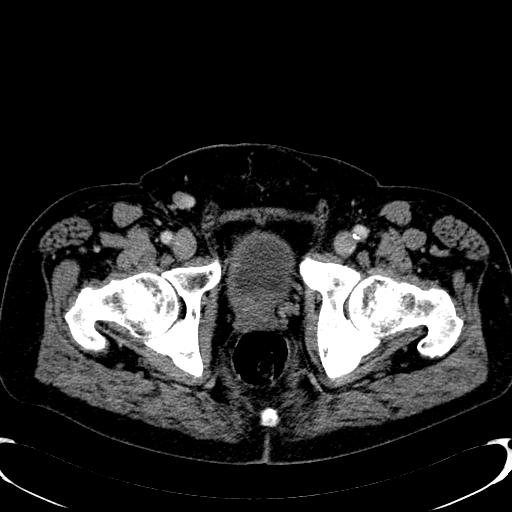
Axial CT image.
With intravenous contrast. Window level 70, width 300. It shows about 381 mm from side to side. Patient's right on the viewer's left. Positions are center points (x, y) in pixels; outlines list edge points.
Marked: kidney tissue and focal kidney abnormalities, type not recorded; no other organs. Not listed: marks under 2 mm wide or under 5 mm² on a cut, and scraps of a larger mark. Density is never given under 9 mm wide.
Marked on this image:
No kidney is on this slice, which lies roughly 18 cm below the level of the kidneys.